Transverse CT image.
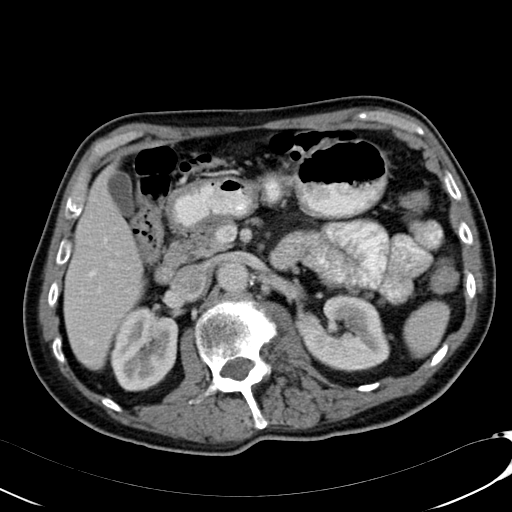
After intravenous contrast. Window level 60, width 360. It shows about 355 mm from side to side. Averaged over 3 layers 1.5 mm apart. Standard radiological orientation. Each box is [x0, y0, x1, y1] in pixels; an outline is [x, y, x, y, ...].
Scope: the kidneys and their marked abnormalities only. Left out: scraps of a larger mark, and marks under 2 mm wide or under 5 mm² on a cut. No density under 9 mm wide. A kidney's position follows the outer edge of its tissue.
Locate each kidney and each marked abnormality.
Right kidney [111, 307, 180, 393]. The left renal parenchyma is at [295, 295, 391, 372], cut through its middle third.
No abnormality is recorded in either kidney on this cut.